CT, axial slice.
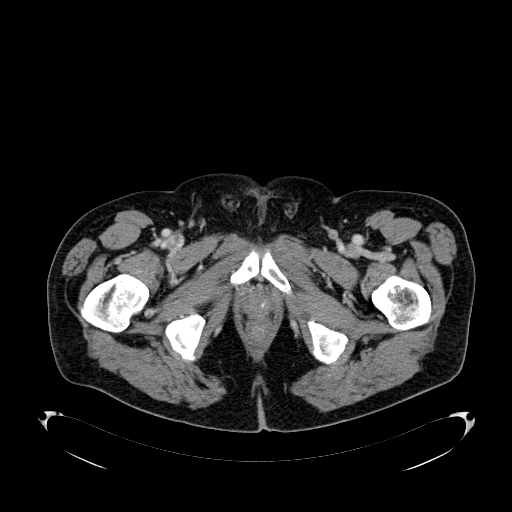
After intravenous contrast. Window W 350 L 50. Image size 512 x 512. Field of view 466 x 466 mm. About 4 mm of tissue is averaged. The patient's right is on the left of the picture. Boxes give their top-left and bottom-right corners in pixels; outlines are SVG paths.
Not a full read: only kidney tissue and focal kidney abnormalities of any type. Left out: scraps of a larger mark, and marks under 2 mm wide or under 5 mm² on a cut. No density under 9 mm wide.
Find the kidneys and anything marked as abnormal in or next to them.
No kidney is on this slice, which lies about 25 cm below the level of the kidneys.